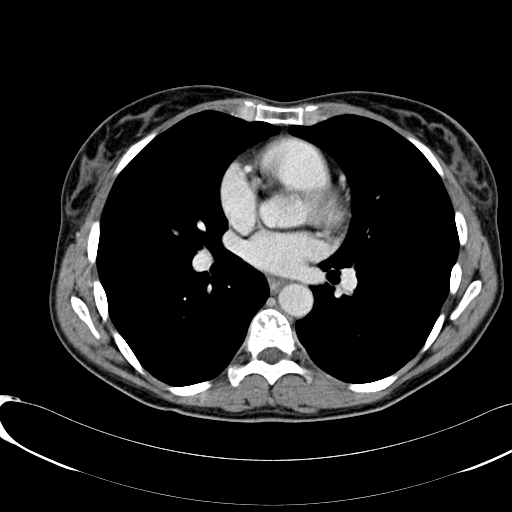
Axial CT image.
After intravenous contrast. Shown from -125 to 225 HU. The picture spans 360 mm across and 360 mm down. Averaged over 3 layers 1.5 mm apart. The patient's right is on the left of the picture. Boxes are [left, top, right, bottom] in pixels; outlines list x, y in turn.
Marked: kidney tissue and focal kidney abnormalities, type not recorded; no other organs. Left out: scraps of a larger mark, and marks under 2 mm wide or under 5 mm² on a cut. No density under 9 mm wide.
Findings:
This slice is about 10 cm above the level of the kidneys and shows no kidney.